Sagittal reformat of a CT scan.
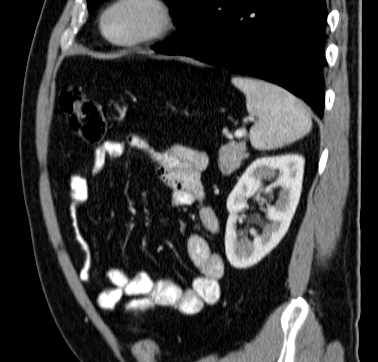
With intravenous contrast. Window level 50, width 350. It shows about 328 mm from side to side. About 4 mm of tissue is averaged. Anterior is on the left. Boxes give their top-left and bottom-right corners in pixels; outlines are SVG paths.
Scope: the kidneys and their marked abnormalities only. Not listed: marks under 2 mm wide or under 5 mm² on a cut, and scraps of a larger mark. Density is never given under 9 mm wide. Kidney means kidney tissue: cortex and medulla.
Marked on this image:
Left kidney x1=223 y1=152 x2=306 y2=271.
No abnormality is recorded in the left kidney on this cut.